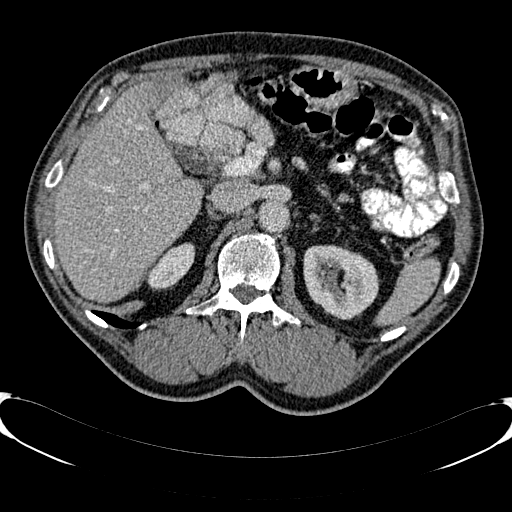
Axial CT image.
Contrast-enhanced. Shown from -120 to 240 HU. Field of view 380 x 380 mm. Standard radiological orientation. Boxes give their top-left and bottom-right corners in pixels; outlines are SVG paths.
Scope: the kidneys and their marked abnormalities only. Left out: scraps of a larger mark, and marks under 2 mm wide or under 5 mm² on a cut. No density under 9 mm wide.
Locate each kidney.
Right kidney tissue: outline M185 242L194 245L193 265L188 272L183 275L173 286L164 289L149 287L146 284V277L156 267L163 257V255L169 249L173 247H178Z; the slice crosses its upper pole. Left kidney tissue: outline M314 246H335L336 248L346 249L344 250L360 256L371 264L376 272L377 293L370 305L364 311L358 312H361L360 314L353 315L350 316L352 317L350 319L338 318L325 310L322 306L316 303L311 298L304 279V255L306 250L308 251L310 248Z; the slice crosses its upper pole.
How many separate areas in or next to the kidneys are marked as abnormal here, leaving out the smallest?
None.
No focal abnormality is marked in either kidney on this image.